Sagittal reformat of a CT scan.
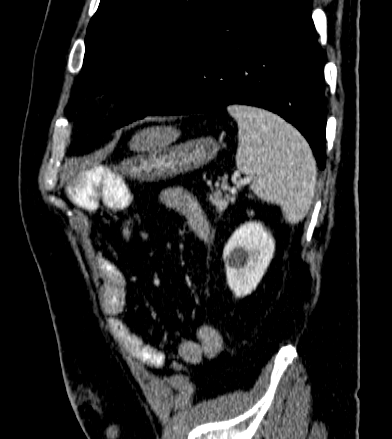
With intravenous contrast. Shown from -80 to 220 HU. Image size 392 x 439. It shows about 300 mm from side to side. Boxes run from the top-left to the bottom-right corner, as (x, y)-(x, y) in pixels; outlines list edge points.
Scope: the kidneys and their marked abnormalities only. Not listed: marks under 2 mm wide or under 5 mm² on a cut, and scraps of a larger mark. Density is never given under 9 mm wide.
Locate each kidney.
Left kidney tissue: outline (249, 221) (258, 221) (265, 226) (265, 228) (274, 238) (275, 253) (266, 270) (265, 276) (262, 278) (256, 290) (248, 296) (237, 298) (233, 295) (227, 284) (226, 265) (236, 270) (240, 270) (245, 267) (249, 258) (244, 249) (237, 247) (229, 252) (224, 262) (223, 251) (224, 245) (232, 233) (241, 225) (244, 225).
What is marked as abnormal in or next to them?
The left kidney has a focal abnormality of 1.8 x 1.8 cm, anterior part, at (224, 246)-(250, 271); about 30 HU inside, hypodense to the adjacent parenchyma (140 HU).